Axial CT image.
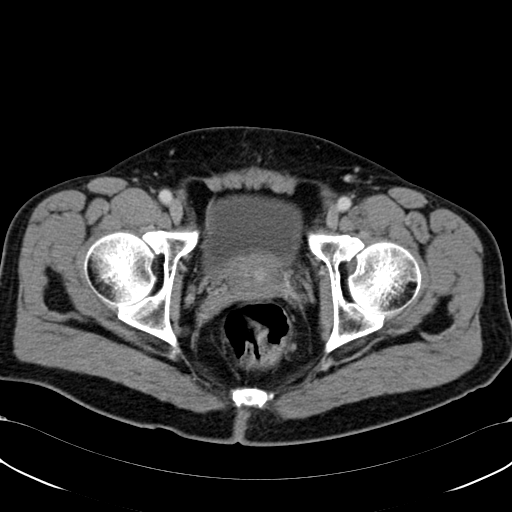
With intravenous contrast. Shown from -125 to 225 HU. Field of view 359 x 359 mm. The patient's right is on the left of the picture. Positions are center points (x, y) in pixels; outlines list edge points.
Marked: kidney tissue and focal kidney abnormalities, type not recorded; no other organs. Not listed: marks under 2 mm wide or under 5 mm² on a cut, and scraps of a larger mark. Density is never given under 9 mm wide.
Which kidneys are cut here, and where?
This slice is about 15 cm below the level of the kidneys and shows no kidney.
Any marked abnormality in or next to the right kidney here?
No.
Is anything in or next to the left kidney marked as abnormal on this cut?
No.